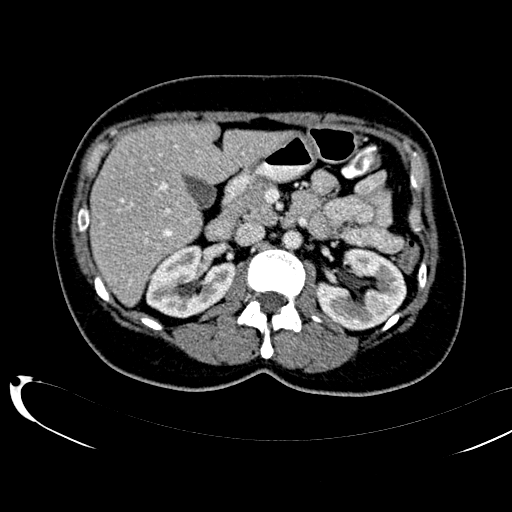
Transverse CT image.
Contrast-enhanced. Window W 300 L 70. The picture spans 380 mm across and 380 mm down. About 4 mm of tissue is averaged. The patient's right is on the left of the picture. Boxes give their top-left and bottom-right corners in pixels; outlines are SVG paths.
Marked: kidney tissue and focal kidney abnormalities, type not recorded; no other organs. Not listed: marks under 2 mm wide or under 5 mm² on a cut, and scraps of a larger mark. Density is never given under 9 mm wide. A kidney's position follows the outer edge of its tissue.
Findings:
Right kidney x1=145 y1=244 x2=237 y2=320. Left kidney tissue: x1=316 y1=248 x2=408 y2=332; the slice crosses its interpolar region.
No focal abnormality is marked in either kidney on this image.